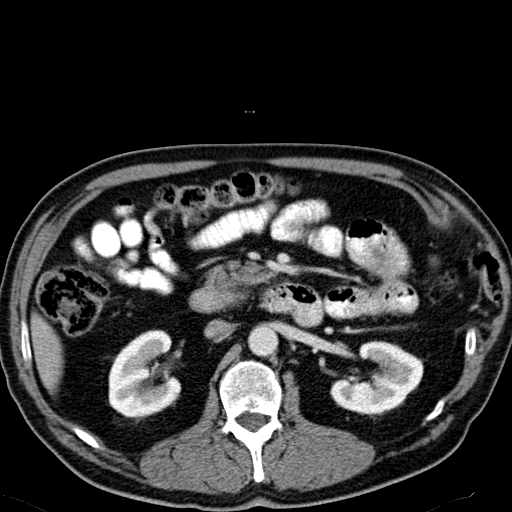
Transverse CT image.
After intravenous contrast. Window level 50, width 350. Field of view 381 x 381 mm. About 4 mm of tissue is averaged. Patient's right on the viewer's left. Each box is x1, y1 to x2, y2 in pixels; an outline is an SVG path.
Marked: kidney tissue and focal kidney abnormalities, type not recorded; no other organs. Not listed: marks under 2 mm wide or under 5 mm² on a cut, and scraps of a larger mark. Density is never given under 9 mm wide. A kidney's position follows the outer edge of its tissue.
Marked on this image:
Right kidney tissue: x1=107 y1=329 x2=182 y2=419; the slice crosses its middle third. Left kidney tissue: x1=329 y1=339 x2=425 y2=416, cut through its middle third.
No focal abnormality is marked in the left kidney on this image.